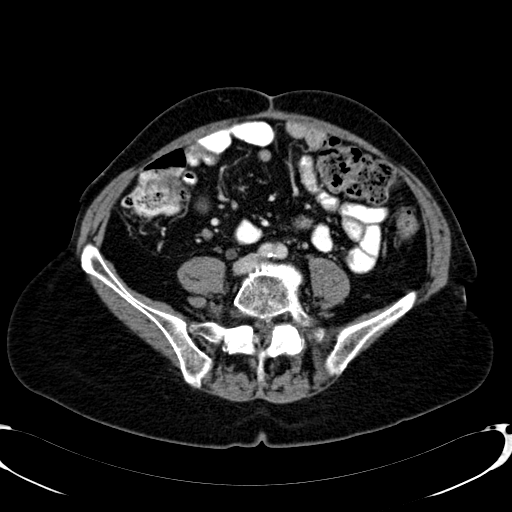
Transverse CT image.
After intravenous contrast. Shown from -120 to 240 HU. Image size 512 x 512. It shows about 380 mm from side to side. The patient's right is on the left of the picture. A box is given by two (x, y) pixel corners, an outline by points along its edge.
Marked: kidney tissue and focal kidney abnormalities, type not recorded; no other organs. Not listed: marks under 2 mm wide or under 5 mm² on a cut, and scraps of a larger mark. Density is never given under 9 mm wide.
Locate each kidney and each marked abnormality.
This slice is about 3 cm below the level of the kidneys and shows no kidney.